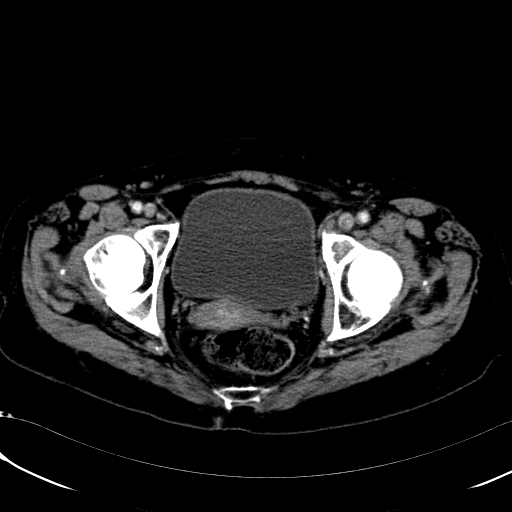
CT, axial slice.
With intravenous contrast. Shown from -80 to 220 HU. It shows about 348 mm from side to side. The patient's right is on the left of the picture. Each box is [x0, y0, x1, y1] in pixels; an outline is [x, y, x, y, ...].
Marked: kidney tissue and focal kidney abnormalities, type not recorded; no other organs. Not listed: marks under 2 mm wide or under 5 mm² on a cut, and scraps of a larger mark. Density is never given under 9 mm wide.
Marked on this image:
No kidney is on this slice, which lies about 15 cm below the level of the kidneys.